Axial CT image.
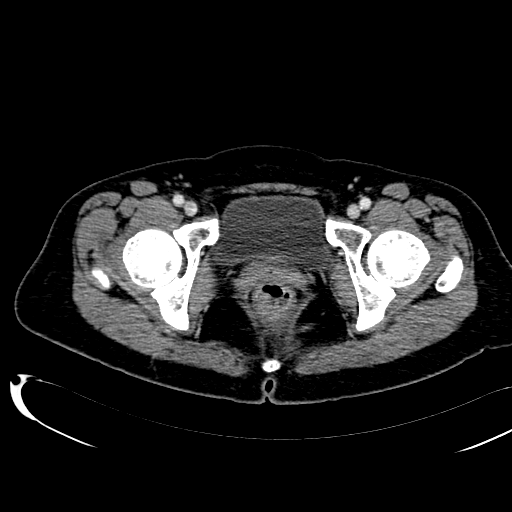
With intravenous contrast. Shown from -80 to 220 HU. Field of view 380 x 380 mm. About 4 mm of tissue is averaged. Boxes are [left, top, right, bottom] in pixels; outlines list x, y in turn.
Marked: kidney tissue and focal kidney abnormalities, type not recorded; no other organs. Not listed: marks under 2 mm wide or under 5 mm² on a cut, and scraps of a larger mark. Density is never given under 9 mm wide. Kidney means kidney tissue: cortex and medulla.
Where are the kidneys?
The slice lies below the level of the kidneys, by about 17 cm; no kidney tissue is cut.
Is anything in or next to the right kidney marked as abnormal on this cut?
No.
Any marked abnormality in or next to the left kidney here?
No.